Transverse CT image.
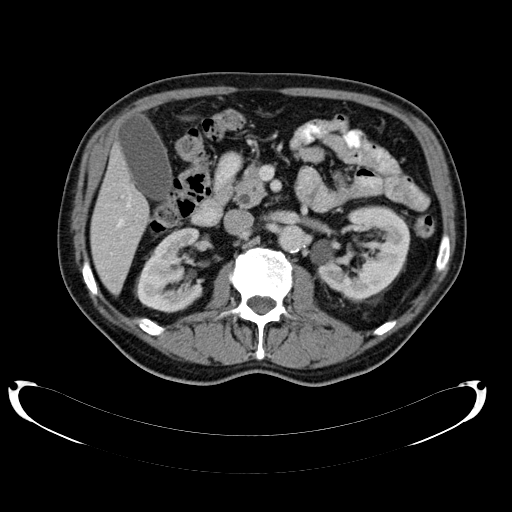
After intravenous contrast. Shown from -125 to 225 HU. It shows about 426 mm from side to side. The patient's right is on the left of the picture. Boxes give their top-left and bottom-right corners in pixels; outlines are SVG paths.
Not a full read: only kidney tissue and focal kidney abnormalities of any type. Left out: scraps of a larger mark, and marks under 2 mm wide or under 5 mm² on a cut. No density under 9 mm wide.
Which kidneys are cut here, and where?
Right kidney x1=135 y1=226 x2=204 y2=314, at the level of its interpolar region. Left kidney tissue: outline M374 207L387 208L393 211L403 220L409 231V247L397 276L390 284L381 291L377 292L368 298H350L345 296L327 283L321 275L320 267L332 261L350 277L355 278L360 274L363 263L367 260L374 258L381 251L382 243L384 240L383 230L377 224L356 226L352 224L350 221V216L354 212L360 209H368Z.
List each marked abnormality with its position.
Abnormality of the left kidney, medial part, 24 x 21 mm, at x1=307 y1=237 x2=336 y2=267; average density 15 HU, near water density.
The right kidney shows no marked abnormality here.